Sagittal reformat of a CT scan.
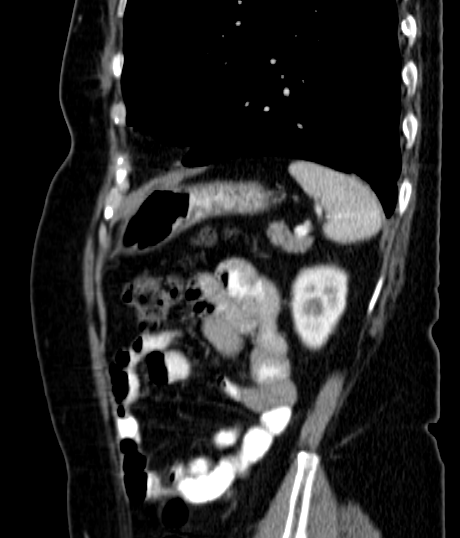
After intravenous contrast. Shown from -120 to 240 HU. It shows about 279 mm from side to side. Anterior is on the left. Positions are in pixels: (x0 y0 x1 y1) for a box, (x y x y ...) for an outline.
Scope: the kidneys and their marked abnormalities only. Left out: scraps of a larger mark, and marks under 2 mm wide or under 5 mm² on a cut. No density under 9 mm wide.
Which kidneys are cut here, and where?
Left kidney tissue: outline (326 267 337 267 342 270 346 282 345 304 337 321 328 331 322 346 318 349 312 349 303 342 295 326 296 321 293 314 294 289 296 282 304 272 312 268).
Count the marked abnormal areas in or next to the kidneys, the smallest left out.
None to list on this cut.